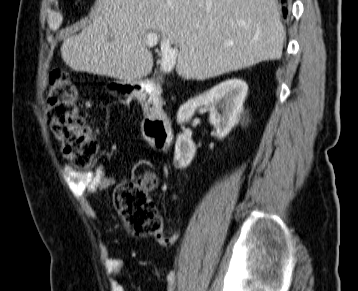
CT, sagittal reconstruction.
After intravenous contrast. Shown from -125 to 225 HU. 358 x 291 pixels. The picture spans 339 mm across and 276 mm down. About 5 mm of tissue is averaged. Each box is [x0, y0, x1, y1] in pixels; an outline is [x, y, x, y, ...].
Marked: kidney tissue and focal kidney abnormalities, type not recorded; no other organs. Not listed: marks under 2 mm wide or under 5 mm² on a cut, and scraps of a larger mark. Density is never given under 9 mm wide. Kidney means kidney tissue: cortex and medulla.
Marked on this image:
Right kidney tissue: in two parts, outline [180, 134, 191, 140, 195, 146, 193, 160, 190, 165, 185, 169, 181, 169, 179, 162, 174, 159, 175, 144] and outline [232, 77, 241, 78, 247, 85, 247, 93, 244, 102, 245, 110, 238, 115, 238, 123, 224, 139, 218, 139, 216, 137, 214, 133, 214, 128, 210, 120, 210, 112, 203, 107, 200, 107, 197, 109, 188, 122, 178, 123, 178, 111, 183, 103, 190, 98, 207, 91, 215, 85, 223, 81, 226, 81].
Focal abnormality of the right kidney, lower third, 9 x 6 mm, at [172, 159, 181, 169].
The right kidney has a focal abnormality of 15 x 12 mm, posterior part, at [236, 111, 252, 129]; average density 5 HU, lower than the kidney tissue beside it (about 125 HU).